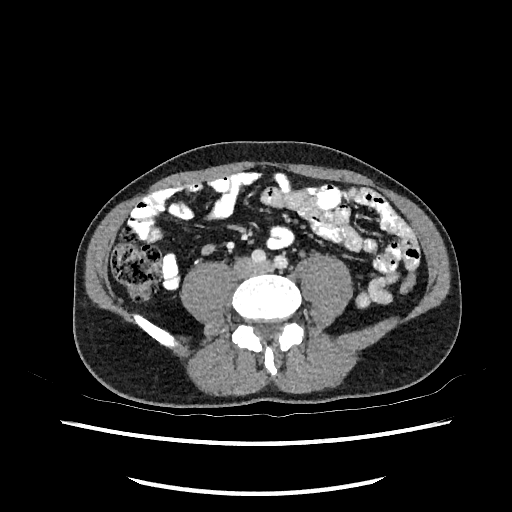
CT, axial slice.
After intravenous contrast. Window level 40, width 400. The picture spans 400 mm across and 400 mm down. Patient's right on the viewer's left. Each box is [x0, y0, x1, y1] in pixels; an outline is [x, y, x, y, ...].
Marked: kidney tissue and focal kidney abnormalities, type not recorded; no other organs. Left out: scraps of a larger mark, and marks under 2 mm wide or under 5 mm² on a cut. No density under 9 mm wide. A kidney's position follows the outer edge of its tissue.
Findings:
This slice is roughly 3 cm below the level of the kidneys and shows no kidney.